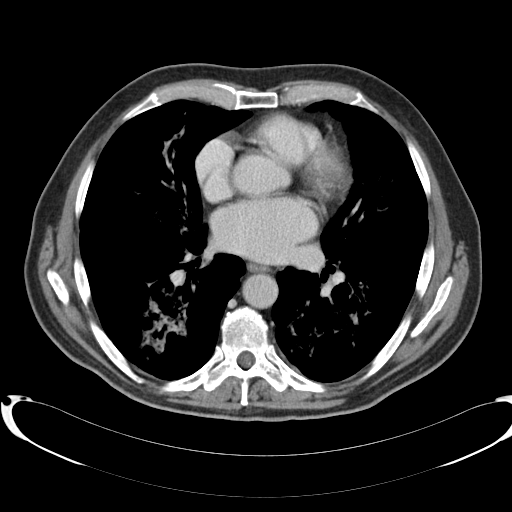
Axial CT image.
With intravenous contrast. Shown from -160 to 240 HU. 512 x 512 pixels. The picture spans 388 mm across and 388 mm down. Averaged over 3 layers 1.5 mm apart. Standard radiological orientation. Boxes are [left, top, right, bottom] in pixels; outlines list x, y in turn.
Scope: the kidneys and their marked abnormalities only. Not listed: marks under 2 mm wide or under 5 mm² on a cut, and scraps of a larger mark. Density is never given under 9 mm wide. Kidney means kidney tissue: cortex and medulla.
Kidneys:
No kidney is on this slice, which lies about 15 cm above the level of the kidneys.